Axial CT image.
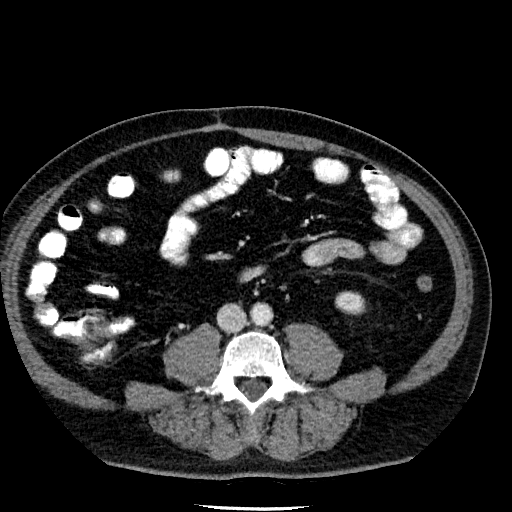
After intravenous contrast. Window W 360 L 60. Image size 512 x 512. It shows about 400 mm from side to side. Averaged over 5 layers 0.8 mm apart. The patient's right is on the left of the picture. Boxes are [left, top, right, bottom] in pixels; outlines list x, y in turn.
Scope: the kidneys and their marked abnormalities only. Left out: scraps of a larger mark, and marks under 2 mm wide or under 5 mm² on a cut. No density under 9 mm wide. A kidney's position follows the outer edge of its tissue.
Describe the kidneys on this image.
The right kidney is not seen on this cut. Left kidney tissue: [335, 290, 365, 315], cut through its lower pole.
The left kidney shows no marked lesion here.